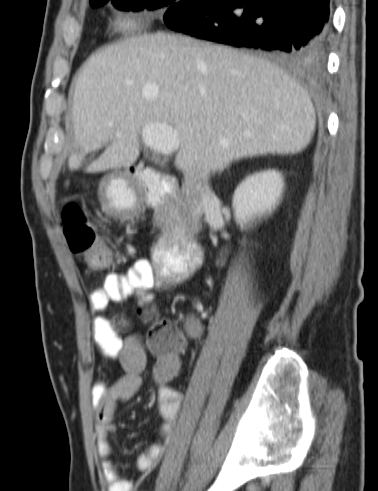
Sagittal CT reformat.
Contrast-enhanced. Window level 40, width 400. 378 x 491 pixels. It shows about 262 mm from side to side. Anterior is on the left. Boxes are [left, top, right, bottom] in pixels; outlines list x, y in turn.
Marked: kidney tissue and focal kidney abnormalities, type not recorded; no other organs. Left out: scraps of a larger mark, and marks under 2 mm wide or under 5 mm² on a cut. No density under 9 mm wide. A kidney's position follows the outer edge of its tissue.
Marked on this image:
Right kidney tissue: [232, 167, 284, 223].
No focal abnormality is marked in the right kidney on this image.